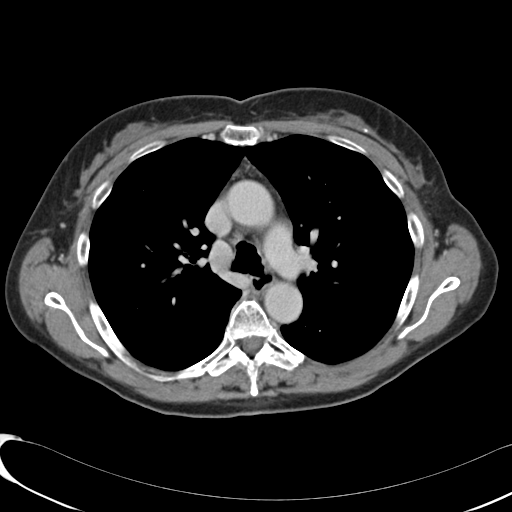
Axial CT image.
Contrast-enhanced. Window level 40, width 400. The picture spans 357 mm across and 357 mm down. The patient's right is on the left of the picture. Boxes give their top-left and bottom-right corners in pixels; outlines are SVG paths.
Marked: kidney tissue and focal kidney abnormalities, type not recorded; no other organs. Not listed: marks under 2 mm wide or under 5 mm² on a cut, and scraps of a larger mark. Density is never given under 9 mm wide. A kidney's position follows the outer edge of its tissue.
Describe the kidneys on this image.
This slice is about 17 cm above the level of the kidneys and shows no kidney.